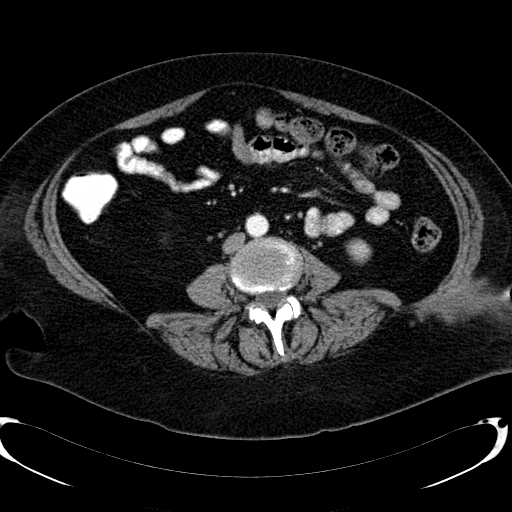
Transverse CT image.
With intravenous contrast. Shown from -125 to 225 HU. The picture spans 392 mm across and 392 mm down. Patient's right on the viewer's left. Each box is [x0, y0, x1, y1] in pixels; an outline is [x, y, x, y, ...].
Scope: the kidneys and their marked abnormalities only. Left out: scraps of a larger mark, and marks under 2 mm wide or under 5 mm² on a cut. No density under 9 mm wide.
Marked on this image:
The right kidney ends at about this level. Left kidney tissue: [345, 238, 373, 264], at the level of its lower pole.
The left kidney shows no marked focal lesion here.